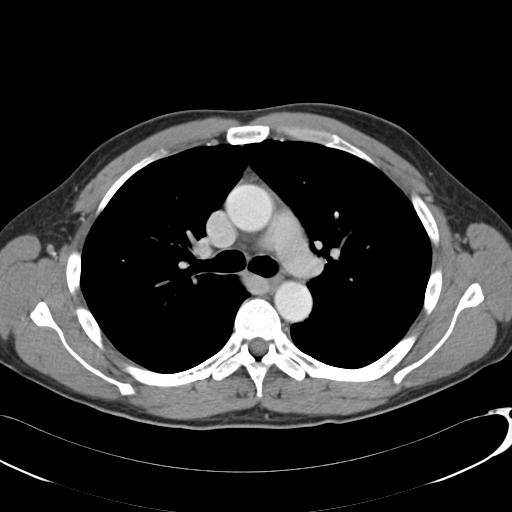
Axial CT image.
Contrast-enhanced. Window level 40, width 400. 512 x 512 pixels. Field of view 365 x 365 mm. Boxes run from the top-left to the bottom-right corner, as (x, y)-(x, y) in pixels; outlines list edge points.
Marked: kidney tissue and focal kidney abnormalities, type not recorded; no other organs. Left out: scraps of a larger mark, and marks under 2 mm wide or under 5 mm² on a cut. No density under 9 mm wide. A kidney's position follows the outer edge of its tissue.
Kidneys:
The slice lies above the level of the kidneys, by roughly 18 cm; no kidney tissue is cut.